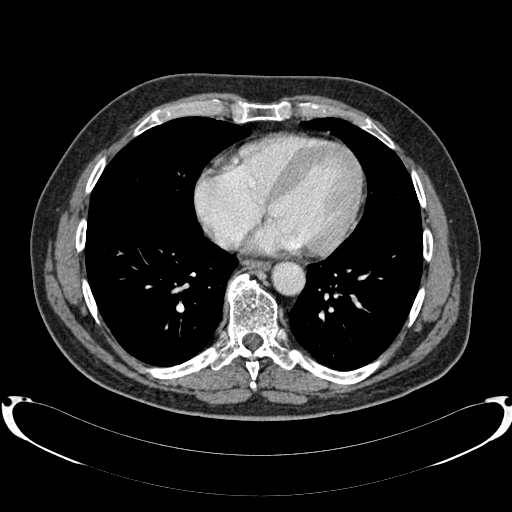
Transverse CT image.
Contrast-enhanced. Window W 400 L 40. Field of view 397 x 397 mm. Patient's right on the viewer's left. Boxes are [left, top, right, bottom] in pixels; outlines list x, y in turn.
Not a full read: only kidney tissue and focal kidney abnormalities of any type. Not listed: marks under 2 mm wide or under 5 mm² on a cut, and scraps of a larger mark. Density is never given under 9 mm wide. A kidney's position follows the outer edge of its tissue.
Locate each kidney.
The slice lies above the level of the kidneys, by about 10 cm; no kidney tissue is cut.
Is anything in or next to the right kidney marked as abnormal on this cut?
No.
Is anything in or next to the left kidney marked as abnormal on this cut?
No.